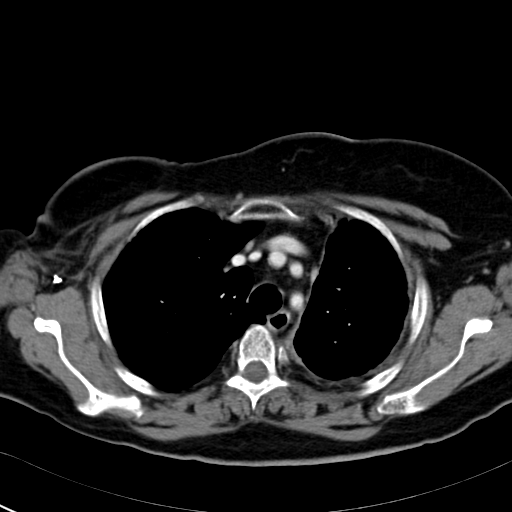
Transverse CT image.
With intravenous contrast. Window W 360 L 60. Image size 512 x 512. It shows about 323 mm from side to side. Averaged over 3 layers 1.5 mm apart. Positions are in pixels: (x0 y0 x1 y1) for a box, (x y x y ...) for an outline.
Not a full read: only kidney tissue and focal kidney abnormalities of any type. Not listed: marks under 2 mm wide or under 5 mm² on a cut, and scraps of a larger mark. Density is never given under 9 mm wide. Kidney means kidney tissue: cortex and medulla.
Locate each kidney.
No kidney is on this slice, which lies roughly 21 cm above the level of the kidneys.
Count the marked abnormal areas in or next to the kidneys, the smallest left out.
None.